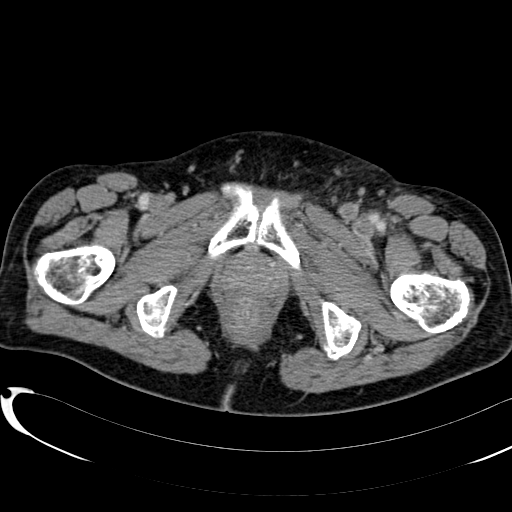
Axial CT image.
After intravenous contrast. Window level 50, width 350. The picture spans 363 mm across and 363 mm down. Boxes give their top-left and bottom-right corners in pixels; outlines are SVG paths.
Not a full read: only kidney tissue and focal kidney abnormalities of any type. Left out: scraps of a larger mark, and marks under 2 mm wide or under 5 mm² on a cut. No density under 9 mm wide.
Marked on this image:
The slice lies below the level of the kidneys, by about 16 cm; no kidney tissue is cut.